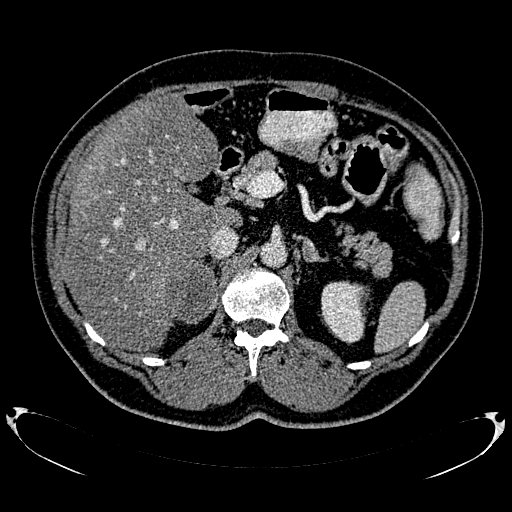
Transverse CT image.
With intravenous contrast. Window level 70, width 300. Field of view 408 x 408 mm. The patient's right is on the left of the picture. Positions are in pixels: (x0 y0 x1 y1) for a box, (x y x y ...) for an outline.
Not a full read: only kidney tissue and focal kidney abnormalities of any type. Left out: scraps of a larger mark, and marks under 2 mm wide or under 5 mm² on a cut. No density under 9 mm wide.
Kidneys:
The right kidney is not seen on this cut. Left kidney tissue: outline (342 281 360 284 369 289 366 306 367 319 364 336 363 338 358 341 355 341 354 343 346 343 345 341 339 339 333 333 333 331 330 329 330 327 324 319 323 308 321 307 321 296 323 295 325 286 330 284 331 282), cut through its upper third.
The left kidney shows no marked lesion here.